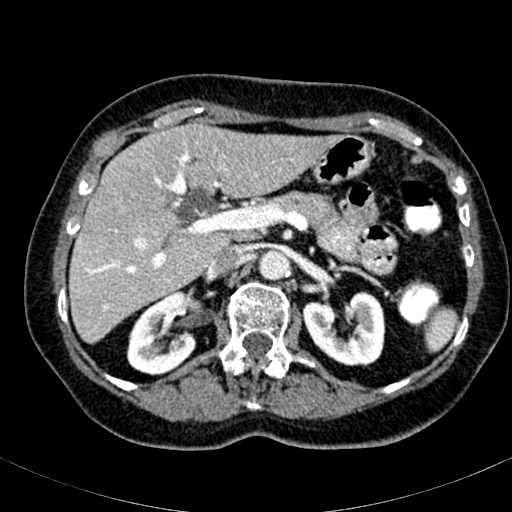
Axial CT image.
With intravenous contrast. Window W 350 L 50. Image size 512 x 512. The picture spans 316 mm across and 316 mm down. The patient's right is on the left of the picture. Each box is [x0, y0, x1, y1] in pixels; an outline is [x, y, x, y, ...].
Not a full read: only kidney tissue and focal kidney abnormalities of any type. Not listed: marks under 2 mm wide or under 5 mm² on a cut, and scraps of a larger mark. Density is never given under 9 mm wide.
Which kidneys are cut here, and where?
Right kidney [125, 292, 196, 376], at the level of its middle third. The left renal parenchyma is at [301, 291, 386, 367].
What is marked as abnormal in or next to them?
No focal abnormality is marked in either kidney on this image.